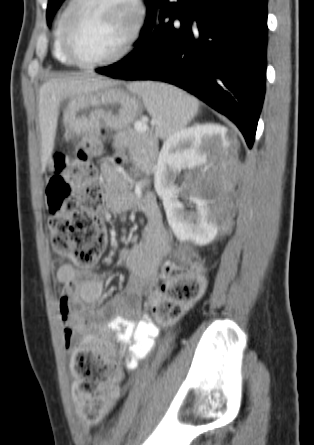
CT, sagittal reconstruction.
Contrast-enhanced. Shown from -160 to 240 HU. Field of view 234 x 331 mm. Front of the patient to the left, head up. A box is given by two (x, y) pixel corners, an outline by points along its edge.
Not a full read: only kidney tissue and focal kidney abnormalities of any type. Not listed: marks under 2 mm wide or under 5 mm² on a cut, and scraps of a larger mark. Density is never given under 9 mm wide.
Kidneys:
Left kidney tissue: outline (204, 123) (222, 125) (229, 129) (225, 135) (225, 137) (226, 140) (229, 141) (231, 145) (225, 149) (221, 153) (221, 155) (211, 155) (206, 163) (197, 166) (195, 169) (191, 169) (186, 172) (184, 176) (185, 181) (182, 184) (182, 188) (186, 191) (194, 192) (193, 194) (196, 197) (209, 200) (210, 203) (208, 206) (210, 209) (216, 213) (216, 223) (220, 226) (220, 236) (218, 239) (207, 246) (197, 246) (189, 239) (188, 239) (187, 241) (182, 241) (179, 239) (171, 228) (163, 201) (156, 191) (155, 174) (158, 166) (158, 159) (161, 148) (167, 139) (179, 131).
20 x 17 mm abnormality of the left kidney, at (174, 240)-(198, 267); attenuation near 50 HU, darker than the nearby kidney tissue (about 150 HU). 80 x 45 mm abnormality of the left kidney, posterior part, outline (231, 129) (236, 131) (237, 140) (240, 145) (237, 160) (240, 163) (241, 170) (243, 172) (241, 177) (243, 183) (242, 185) (237, 185) (233, 187) (234, 189) (238, 192) (238, 200) (236, 202) (238, 204) (237, 211) (234, 216) (228, 217) (225, 220) (228, 224) (232, 224) (230, 233) (226, 234) (225, 237) (220, 237) (220, 227) (215, 223) (217, 218) (216, 214) (211, 211) (208, 207) (210, 202) (208, 200) (195, 197) (193, 195) (193, 192) (185, 191) (181, 188) (181, 185) (185, 180) (184, 175) (186, 171) (194, 169) (197, 165) (205, 163) (210, 155) (219, 155) (222, 150) (230, 144) (230, 143) (226, 141) (225, 134) (227, 131); about 60 HU inside, darker than the nearby kidney tissue (about 105 HU).
Impression: two separate marked areas on this image, the largest 80 x 45 mm on the left.